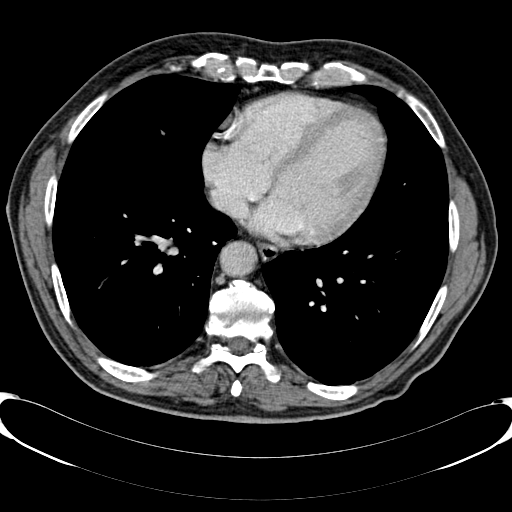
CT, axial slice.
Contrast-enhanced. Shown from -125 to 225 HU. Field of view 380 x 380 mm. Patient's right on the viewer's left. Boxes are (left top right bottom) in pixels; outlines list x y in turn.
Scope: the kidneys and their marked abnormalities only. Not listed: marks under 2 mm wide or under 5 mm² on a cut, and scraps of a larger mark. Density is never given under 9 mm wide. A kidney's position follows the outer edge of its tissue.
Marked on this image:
This slice is about 9 cm above the level of the kidneys and shows no kidney.